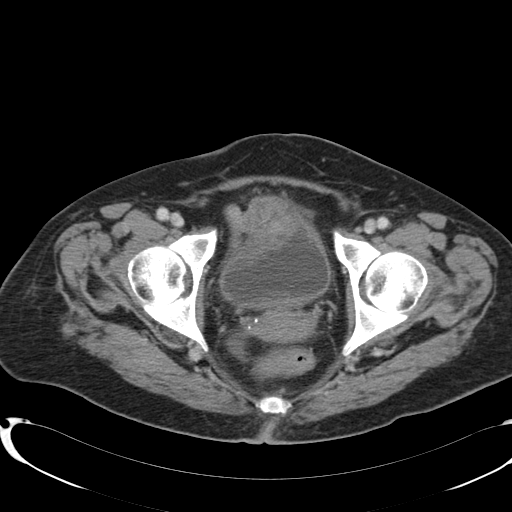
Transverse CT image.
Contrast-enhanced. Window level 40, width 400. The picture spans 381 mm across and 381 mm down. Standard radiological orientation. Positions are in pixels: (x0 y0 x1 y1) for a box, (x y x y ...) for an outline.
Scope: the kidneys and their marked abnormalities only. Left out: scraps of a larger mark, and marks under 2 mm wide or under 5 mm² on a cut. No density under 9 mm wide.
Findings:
No kidney is on this slice, which lies roughly 15 cm below the level of the kidneys.